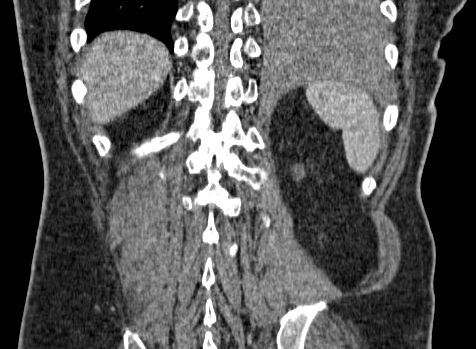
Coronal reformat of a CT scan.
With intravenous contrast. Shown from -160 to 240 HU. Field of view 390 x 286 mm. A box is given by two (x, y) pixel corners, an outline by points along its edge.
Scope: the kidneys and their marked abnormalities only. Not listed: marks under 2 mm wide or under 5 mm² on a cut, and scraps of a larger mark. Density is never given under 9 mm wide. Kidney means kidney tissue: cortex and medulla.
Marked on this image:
The right kidney is not seen on this cut. On the left, this cut meets only the abnormality; it joins the kidney tissue on other slices.
Abnormality of the left kidney, 17 mm, at (290, 162)-(307, 184).